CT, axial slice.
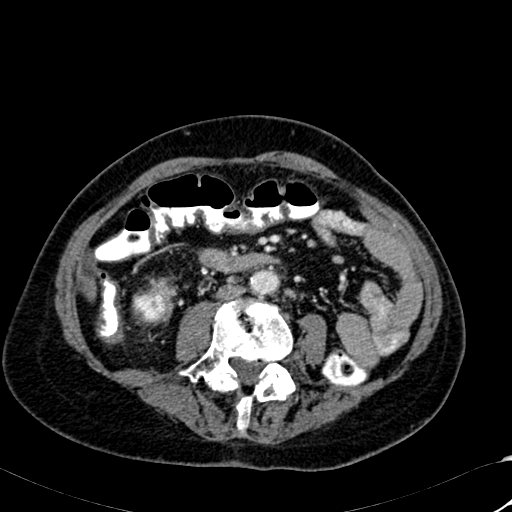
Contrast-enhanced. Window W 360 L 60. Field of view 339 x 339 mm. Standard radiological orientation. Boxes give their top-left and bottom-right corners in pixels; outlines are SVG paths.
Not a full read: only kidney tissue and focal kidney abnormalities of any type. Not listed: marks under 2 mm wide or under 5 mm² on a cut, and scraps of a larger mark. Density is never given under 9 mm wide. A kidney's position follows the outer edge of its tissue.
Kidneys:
The right renal parenchyma is at x1=131 y1=278 x2=176 y2=326; the slice crosses its lower third. No left kidney on this image.
The right kidney shows no marked focal lesion here.